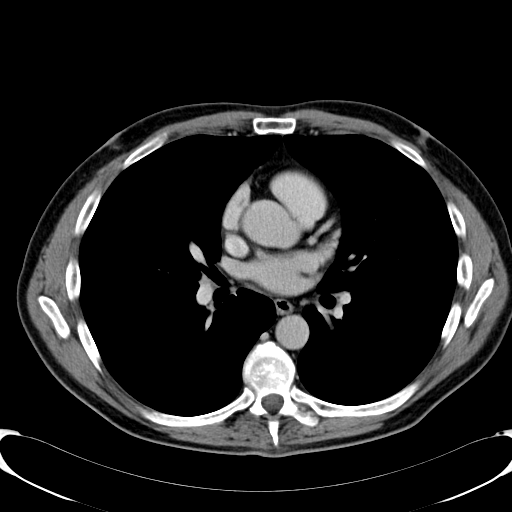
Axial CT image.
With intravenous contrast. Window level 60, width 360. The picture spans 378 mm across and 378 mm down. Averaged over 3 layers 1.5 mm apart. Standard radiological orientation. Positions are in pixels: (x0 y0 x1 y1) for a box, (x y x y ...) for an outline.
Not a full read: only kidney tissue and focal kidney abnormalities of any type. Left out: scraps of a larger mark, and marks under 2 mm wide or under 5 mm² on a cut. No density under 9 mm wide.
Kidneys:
The slice lies above the level of the kidney, by roughly 14 cm; no kidney tissue is cut.